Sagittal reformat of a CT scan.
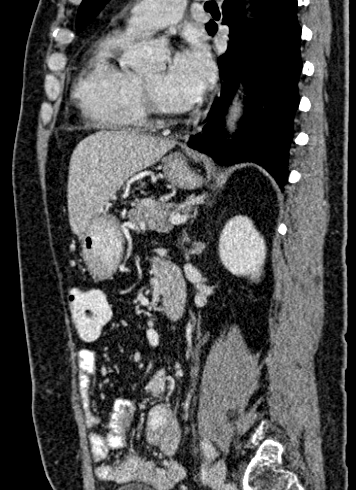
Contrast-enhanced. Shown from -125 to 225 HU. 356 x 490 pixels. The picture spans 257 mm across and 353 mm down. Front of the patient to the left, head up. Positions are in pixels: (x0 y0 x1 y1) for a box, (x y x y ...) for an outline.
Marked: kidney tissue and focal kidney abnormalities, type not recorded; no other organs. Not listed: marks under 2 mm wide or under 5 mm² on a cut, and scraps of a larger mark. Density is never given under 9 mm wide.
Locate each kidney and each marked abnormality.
Left kidney tissue: (217 213 268 285).
No abnormality is recorded in the left kidney on this cut.